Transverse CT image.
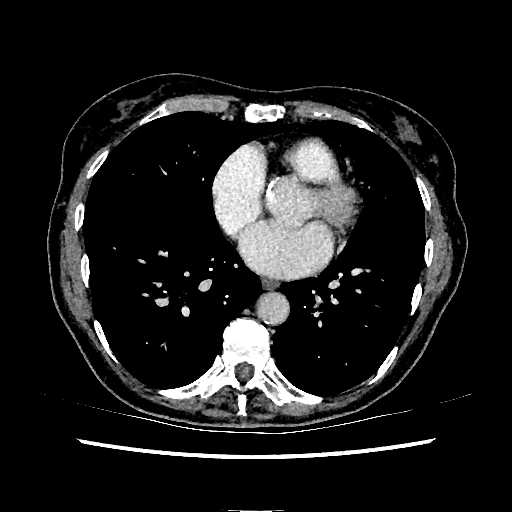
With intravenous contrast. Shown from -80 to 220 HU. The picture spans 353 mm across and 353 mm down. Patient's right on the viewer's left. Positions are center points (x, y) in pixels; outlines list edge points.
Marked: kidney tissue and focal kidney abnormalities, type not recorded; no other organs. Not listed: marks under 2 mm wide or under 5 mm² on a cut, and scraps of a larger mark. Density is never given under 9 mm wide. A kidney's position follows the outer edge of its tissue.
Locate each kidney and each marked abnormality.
The slice lies above the level of the kidneys, by roughly 9 cm; no kidney tissue is cut.